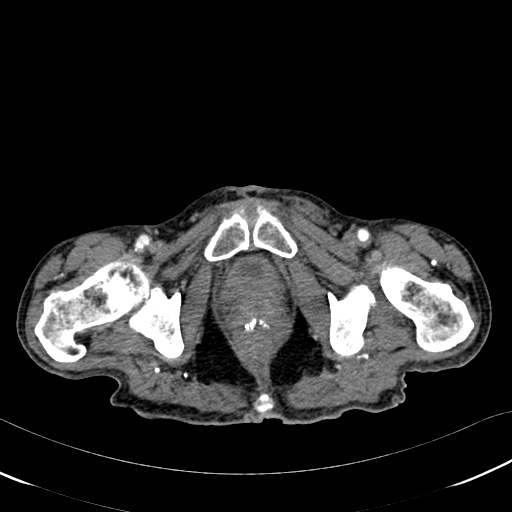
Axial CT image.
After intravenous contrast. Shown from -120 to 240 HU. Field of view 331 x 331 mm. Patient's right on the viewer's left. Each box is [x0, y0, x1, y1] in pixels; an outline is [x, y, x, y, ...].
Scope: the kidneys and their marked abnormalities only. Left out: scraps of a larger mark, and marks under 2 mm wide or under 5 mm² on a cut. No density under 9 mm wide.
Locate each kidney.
This slice is about 21 cm below the level of the kidneys and shows no kidney.
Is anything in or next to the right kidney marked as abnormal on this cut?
No.
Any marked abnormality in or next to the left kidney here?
No.